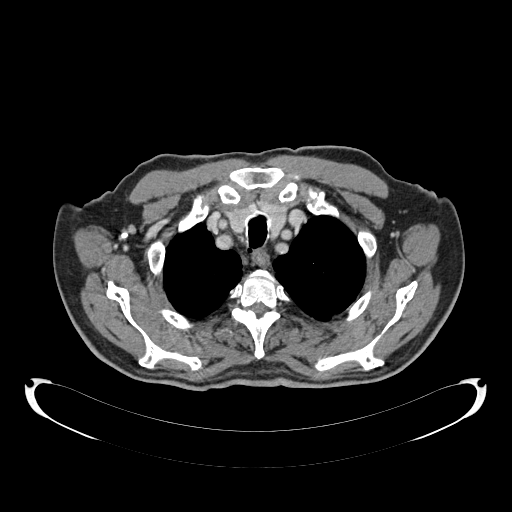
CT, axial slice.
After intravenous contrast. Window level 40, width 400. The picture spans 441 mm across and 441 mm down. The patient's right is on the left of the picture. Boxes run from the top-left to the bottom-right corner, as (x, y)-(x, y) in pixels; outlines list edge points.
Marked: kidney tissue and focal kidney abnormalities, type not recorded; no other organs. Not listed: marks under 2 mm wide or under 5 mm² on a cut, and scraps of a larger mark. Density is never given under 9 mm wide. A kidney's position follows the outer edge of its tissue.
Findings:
The slice lies above the level of the kidneys, by about 24 cm; no kidney tissue is cut.